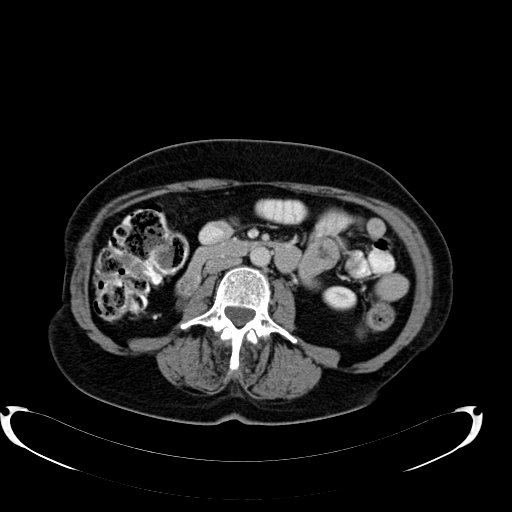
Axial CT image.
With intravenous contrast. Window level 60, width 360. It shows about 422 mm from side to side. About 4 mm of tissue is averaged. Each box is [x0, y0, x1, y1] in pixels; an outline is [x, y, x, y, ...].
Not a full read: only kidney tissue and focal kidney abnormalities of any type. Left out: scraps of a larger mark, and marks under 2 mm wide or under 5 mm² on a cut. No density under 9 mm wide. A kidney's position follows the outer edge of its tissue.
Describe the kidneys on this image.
No right kidney on this image. Left kidney [322, 284, 359, 311], at the level of its lower pole.
No focal abnormality is recorded in the left kidney on this cut.